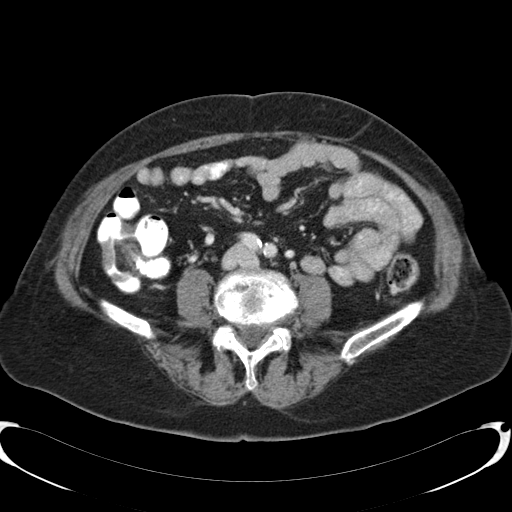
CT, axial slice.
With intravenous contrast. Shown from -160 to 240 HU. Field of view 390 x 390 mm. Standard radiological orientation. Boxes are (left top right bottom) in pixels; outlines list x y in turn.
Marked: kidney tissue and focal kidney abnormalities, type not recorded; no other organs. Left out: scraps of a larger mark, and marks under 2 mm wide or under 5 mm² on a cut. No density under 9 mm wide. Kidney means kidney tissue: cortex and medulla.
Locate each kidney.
This slice is less than 3 cm below the level of the kidney and shows no kidney.
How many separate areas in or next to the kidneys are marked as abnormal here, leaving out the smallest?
None.